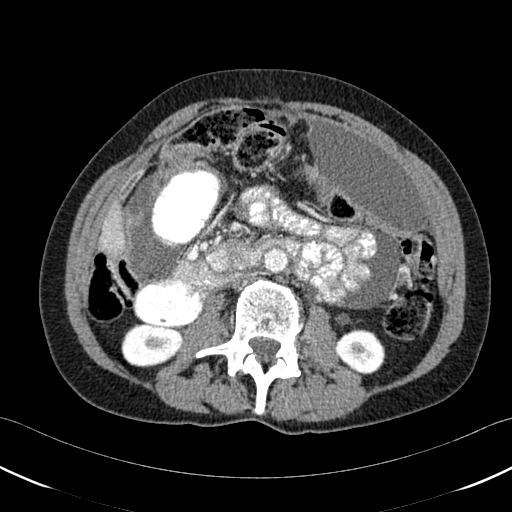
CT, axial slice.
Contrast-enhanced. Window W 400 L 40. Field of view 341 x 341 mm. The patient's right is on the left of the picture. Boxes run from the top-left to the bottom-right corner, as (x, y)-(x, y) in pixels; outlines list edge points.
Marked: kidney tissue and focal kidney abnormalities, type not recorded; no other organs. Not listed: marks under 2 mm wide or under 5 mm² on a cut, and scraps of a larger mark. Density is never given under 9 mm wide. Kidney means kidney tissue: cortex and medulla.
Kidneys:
The right renal parenchyma is at (122, 324)-(183, 368); the slice crosses its lower third. Left kidney tissue: (334, 328)-(386, 376), at the level of its lower third.
No lesion is recorded in either kidney on this cut.